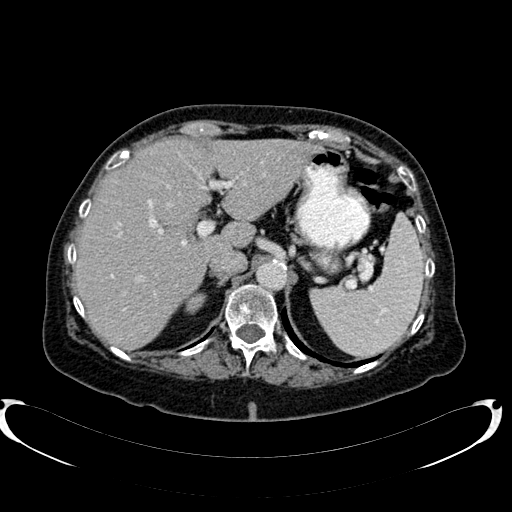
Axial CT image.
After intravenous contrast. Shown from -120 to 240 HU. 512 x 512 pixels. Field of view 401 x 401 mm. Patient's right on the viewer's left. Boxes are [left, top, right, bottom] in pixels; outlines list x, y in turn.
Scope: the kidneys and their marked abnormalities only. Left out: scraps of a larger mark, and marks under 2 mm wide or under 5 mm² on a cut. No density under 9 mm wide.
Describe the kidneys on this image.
The right renal parenchyma is at [182, 290, 208, 316]; the slice crosses its upper third. No left kidney on this image.
No focal abnormality is marked in the right kidney on this image.